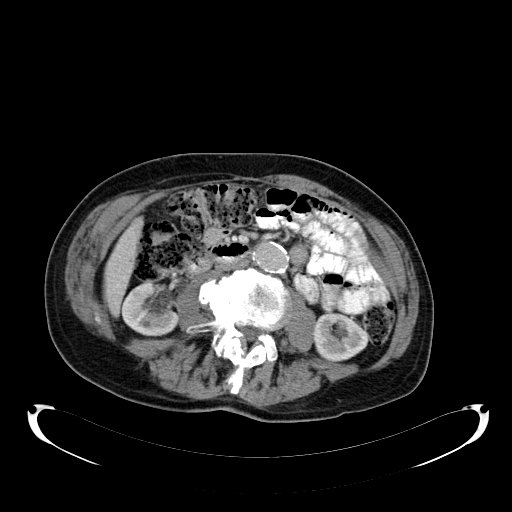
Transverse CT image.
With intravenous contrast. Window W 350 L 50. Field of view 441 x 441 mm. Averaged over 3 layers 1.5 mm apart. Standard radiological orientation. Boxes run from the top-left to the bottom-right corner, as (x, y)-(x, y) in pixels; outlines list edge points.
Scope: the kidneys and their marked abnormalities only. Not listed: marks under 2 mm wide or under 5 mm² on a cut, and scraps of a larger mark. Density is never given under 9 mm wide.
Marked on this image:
Right kidney tissue: outline (147, 281) (151, 281) (154, 287) (153, 294) (146, 299) (145, 307) (149, 309) (150, 312) (173, 311) (179, 317) (178, 324) (176, 325) (173, 331) (167, 333) (165, 336) (143, 336) (141, 333) (132, 330) (125, 323) (122, 316) (122, 305) (125, 298) (129, 295) (132, 290) (139, 286) (140, 284), cut through its interpolar region. Left kidney tissue: outline (325, 313) (339, 313) (352, 318) (355, 322) (358, 323) (368, 333) (369, 341) (366, 348) (363, 349) (360, 353) (353, 356) (351, 359) (344, 361) (329, 361) (322, 358) (317, 352) (315, 345) (313, 344) (313, 337) (315, 326) (317, 326) (317, 320) (320, 316) (324, 315); the slice crosses its lower pole.
The left kidney shows no marked focal abnormality here.